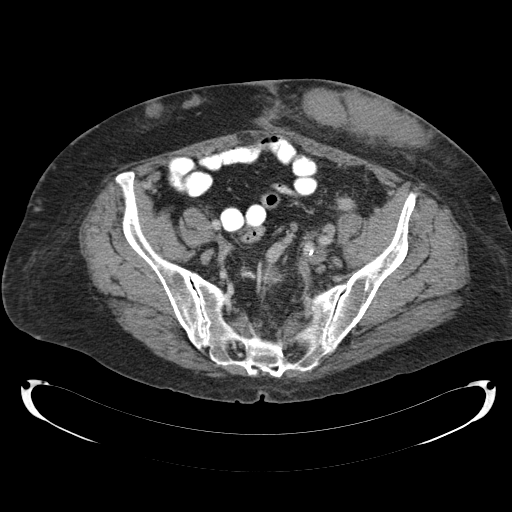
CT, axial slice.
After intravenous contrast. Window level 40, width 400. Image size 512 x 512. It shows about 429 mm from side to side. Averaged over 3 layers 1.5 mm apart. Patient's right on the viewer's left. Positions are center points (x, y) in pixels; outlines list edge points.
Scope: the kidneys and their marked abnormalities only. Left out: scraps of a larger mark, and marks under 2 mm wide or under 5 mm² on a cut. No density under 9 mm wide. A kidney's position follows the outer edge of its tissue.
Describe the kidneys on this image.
This slice is roughly 10 cm below the level of the kidney and shows no kidney.